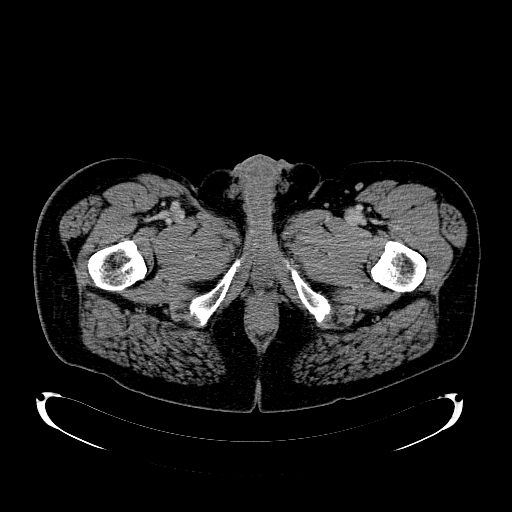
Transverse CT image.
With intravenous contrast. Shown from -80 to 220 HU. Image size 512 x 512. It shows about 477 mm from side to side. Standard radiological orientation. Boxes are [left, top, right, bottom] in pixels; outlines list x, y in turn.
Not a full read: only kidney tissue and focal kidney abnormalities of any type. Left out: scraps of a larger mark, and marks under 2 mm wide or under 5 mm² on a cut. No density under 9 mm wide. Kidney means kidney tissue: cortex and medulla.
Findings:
This slice is about 26 cm below the level of the kidneys and shows no kidney.